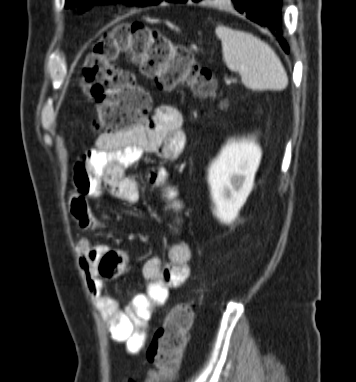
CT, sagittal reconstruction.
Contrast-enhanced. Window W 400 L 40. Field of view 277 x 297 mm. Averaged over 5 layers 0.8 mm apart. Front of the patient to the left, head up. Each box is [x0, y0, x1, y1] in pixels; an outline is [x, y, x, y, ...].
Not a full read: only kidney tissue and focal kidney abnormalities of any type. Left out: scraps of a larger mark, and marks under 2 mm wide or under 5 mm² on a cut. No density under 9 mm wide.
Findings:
The left renal parenchyma is at [206, 137, 264, 225].